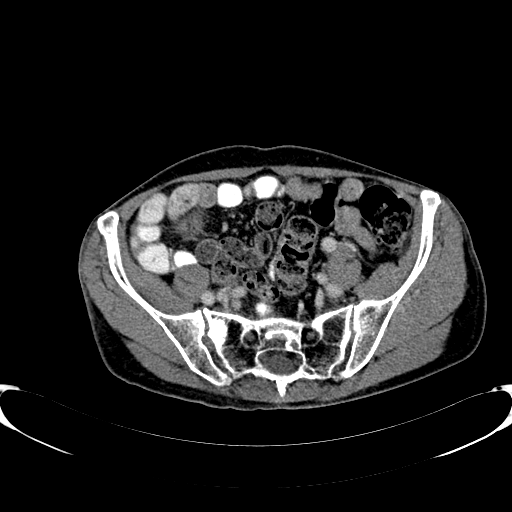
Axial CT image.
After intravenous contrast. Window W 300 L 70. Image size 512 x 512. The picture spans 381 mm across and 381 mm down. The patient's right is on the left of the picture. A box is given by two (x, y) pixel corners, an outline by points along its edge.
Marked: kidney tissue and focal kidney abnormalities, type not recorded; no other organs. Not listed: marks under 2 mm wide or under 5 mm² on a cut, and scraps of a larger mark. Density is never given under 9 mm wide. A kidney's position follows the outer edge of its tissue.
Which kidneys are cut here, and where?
This slice is about 5 cm below the level of the kidneys and shows no kidney.
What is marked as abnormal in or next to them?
None.